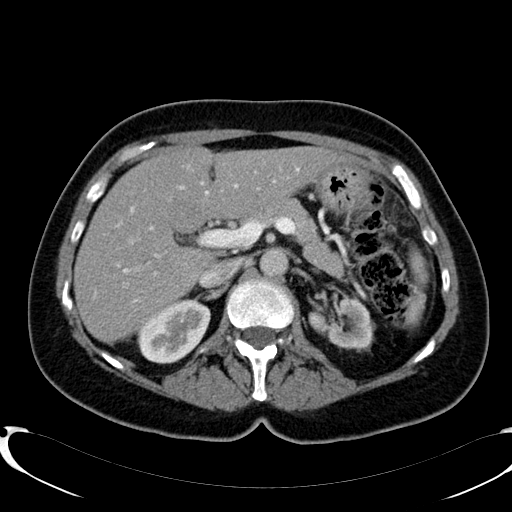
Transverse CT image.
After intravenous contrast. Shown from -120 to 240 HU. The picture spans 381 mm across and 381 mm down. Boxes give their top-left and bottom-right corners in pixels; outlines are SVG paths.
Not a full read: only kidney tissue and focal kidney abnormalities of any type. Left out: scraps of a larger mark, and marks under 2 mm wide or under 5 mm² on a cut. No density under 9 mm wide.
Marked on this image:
Right kidney tissue: x1=136 y1=299 x2=213 y2=366, at the level of its upper third. Left kidney x1=306 y1=296 x2=376 y2=351, at the level of its middle third.
No focal abnormality is marked in either kidney on this image.